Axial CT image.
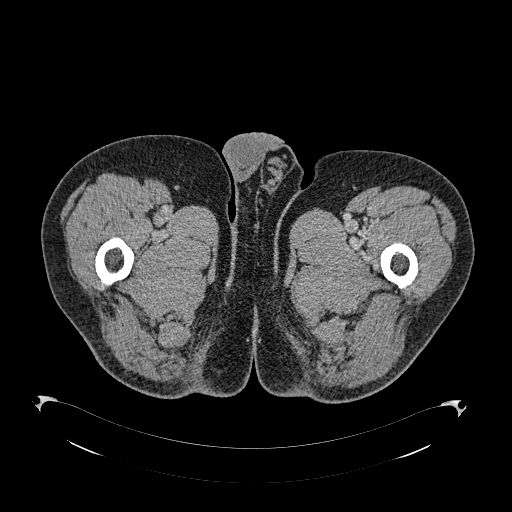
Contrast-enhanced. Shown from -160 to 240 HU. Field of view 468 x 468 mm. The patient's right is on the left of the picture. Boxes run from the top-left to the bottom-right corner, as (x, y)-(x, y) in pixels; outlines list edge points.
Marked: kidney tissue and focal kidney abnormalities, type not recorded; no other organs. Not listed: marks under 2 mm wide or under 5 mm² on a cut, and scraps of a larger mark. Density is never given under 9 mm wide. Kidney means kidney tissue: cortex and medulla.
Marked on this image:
No kidney is on this slice, which lies roughly 32 cm below the level of the kidneys.